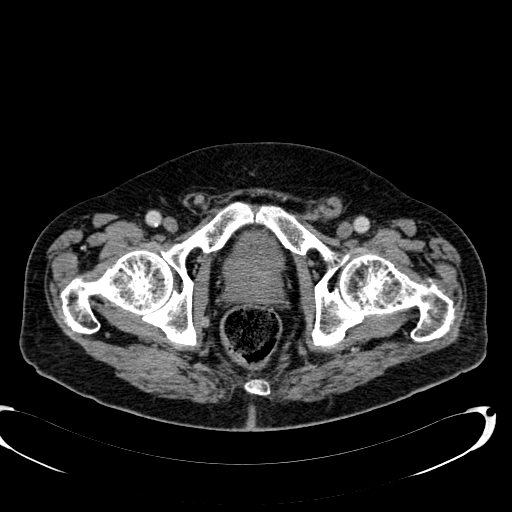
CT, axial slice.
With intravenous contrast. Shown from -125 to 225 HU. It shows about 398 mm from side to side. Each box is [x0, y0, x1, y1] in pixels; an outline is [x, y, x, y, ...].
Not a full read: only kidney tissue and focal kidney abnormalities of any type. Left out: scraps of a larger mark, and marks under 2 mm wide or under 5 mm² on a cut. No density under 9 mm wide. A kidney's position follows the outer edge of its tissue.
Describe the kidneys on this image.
This slice is about 20 cm below the level of the kidneys and shows no kidney.